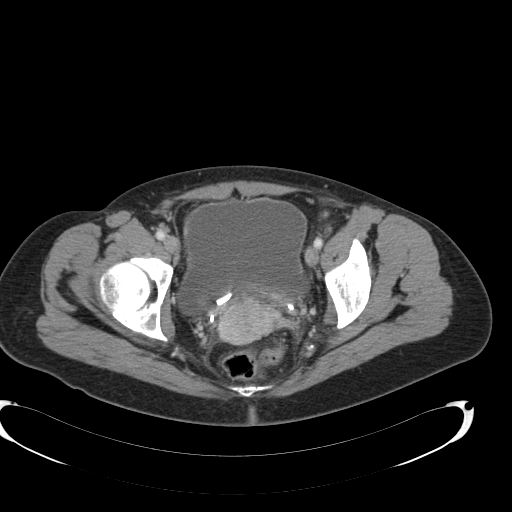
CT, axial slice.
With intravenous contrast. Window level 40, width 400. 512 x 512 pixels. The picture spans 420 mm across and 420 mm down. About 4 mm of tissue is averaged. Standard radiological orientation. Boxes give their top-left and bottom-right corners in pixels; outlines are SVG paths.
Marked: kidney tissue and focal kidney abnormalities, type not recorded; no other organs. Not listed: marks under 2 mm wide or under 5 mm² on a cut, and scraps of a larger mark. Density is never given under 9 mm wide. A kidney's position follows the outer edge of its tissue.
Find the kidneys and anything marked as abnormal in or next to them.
No kidney is on this slice, which lies roughly 16 cm below the level of the kidneys.